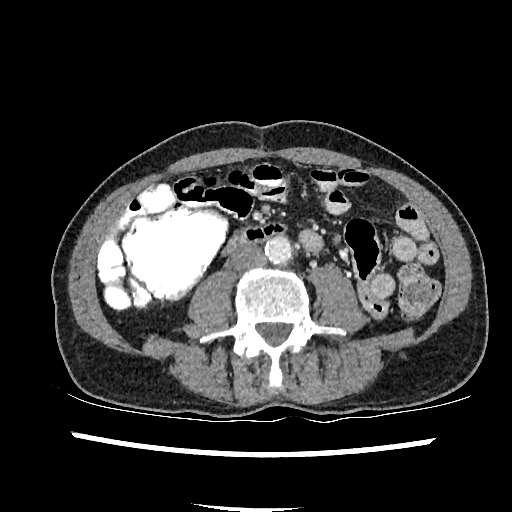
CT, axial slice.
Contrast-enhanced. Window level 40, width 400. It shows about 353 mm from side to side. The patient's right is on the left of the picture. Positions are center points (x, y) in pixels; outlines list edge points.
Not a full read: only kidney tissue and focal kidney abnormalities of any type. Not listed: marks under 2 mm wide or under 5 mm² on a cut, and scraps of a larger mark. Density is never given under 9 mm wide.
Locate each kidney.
This slice is less than 3 cm below the level of the kidneys and shows no kidney.
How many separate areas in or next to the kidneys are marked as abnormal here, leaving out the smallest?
None.